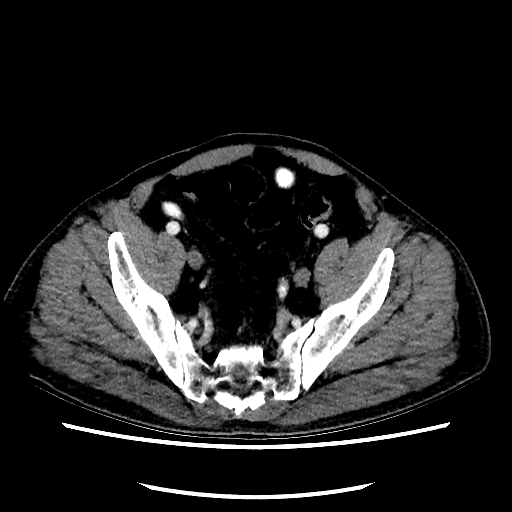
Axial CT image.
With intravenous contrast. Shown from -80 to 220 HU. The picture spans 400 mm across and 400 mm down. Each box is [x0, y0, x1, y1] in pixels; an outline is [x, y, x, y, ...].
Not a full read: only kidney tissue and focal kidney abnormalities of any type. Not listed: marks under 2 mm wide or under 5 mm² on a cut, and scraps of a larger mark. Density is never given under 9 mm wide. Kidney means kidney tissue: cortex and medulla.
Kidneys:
No kidney is on this slice, which lies about 12 cm below the level of the kidneys.